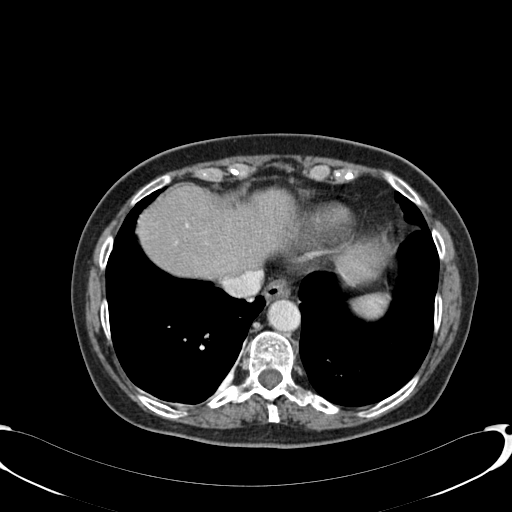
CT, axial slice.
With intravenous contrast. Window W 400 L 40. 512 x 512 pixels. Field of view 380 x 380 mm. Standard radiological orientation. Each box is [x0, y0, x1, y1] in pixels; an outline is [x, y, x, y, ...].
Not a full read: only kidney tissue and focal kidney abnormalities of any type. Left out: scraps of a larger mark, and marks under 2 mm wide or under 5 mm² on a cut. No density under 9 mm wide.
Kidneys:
This slice is roughly 5 cm above the level of the kidneys and shows no kidney.